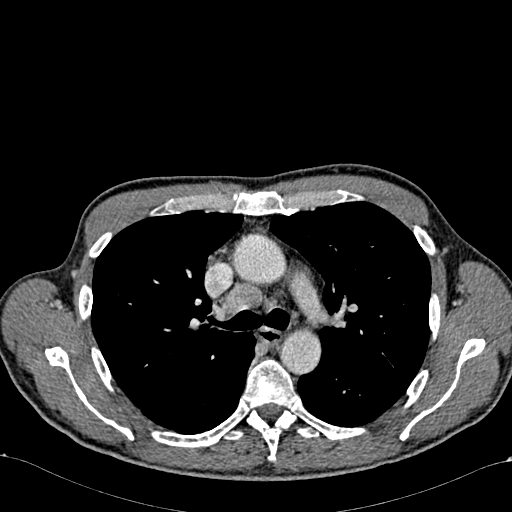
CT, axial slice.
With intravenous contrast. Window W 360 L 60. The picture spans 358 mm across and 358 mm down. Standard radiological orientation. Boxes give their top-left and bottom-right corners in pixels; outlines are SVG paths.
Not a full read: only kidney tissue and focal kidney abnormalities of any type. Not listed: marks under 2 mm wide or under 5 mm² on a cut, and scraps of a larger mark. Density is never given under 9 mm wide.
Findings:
This slice is about 18 cm above the level of the kidney and shows no kidney.